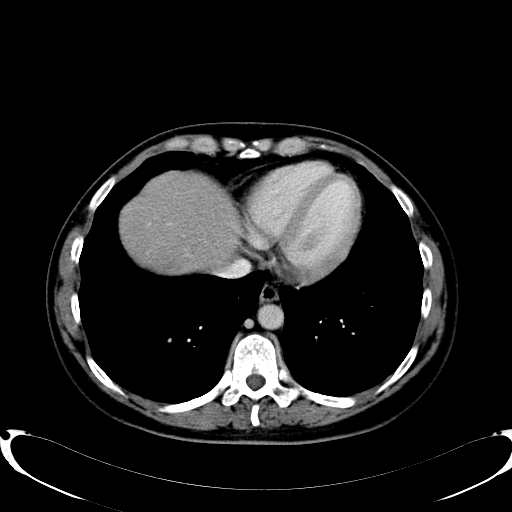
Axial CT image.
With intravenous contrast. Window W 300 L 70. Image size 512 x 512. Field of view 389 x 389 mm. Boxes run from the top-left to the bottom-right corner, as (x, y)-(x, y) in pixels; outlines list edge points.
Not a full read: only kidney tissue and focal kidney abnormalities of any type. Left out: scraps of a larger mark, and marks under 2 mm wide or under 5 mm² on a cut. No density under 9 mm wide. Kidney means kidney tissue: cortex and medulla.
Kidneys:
No kidney is on this slice, which lies about 6 cm above the level of the kidneys.